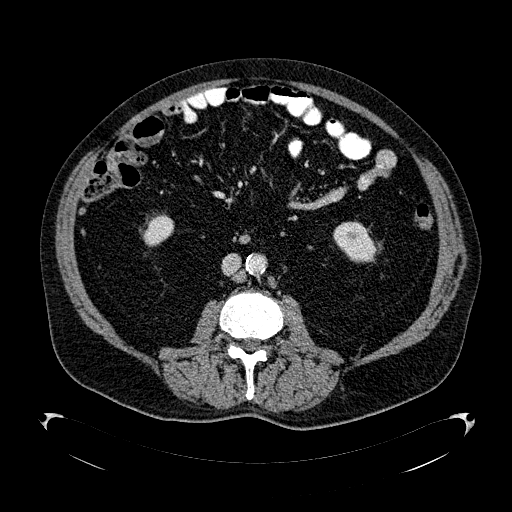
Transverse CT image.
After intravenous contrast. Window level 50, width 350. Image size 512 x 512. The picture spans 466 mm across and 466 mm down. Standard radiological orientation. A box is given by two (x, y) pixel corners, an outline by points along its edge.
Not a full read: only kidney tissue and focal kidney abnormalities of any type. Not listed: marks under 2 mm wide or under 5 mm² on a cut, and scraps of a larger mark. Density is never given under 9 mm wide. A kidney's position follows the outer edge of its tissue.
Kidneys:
Right kidney (142, 213)-(176, 249). Left kidney tissue: (332, 220)-(378, 265).
No focal abnormality is marked in either kidney on this image.